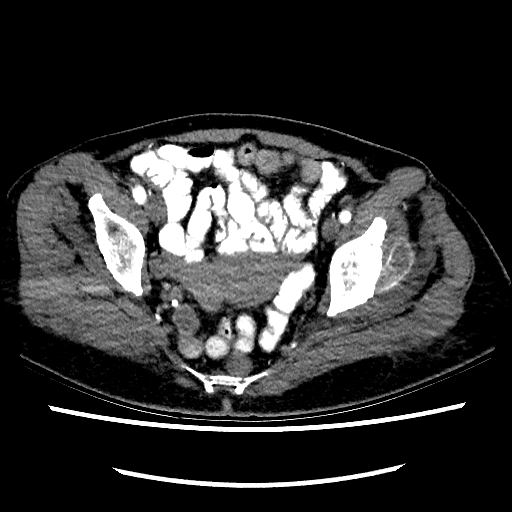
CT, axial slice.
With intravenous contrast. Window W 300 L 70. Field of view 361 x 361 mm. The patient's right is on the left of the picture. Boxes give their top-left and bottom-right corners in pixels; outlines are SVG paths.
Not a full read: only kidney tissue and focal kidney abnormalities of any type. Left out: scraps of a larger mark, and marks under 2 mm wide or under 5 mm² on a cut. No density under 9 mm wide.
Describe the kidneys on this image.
The slice lies below the level of the kidneys, by about 11 cm; no kidney tissue is cut.